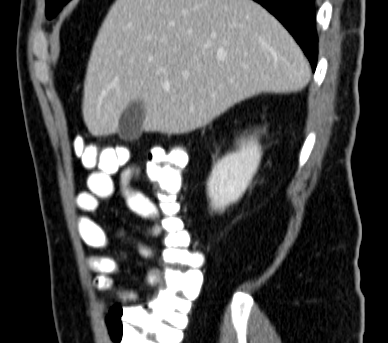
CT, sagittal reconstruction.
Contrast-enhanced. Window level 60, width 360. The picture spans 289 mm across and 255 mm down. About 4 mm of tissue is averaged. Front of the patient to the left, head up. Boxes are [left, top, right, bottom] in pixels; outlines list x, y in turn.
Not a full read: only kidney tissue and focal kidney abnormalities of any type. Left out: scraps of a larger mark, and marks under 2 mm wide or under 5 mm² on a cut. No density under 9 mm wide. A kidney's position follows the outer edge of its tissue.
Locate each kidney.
Right kidney tissue: [206, 132, 263, 210].
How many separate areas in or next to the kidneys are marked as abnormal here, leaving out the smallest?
None.
The right kidney shows no marked focal lesion here.